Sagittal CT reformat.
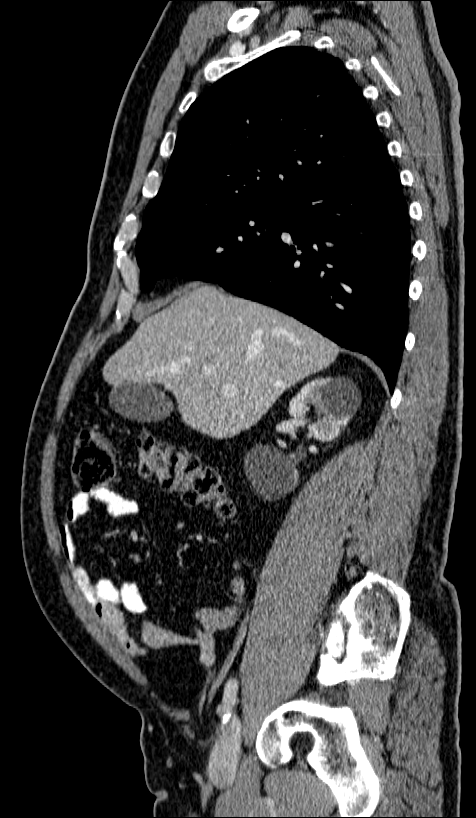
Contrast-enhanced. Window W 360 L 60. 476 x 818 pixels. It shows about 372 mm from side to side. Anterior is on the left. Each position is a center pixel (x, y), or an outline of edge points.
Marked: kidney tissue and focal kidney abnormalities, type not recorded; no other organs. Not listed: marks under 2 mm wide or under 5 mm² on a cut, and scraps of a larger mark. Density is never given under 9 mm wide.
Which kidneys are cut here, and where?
Right kidney tissue: outline (324, 378) (330, 379) (320, 390) (320, 394) (325, 406) (329, 407) (327, 411) (335, 418) (330, 419) (340, 420) (347, 416) (351, 417) (350, 421) (344, 427) (337, 428) (340, 430) (340, 433) (338, 436) (329, 442) (320, 442) (310, 432) (310, 428) (316, 418) (321, 415) (316, 413) (315, 407) (313, 405) (311, 405) (308, 408) (306, 417) (304, 419) (293, 417) (289, 413) (291, 401) (299, 390) (310, 382) (315, 382) (317, 380) (322, 380).
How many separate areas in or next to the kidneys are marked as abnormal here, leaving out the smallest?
Three.
The right kidney has a lesion of 46 mm, lower pole, outline (258, 445) (272, 445) (279, 449) (291, 461) (295, 476) (294, 484) (289, 493) (286, 494) (283, 499) (279, 501) (263, 501) (259, 497) (257, 497) (253, 490) (252, 483) (248, 480) (246, 476) (243, 459) (253, 447); about 5 HU inside, darker than the nearby kidney tissue (about 50 HU).
Lesion of the right kidney, posterior upper pole, 36 mm, at center (340, 399); average density 5 HU, close to water in density, hypodense to the adjacent parenchyma (70 HU).
Lesion of the right kidney, posterior part, 5 mm, at center (340, 428).